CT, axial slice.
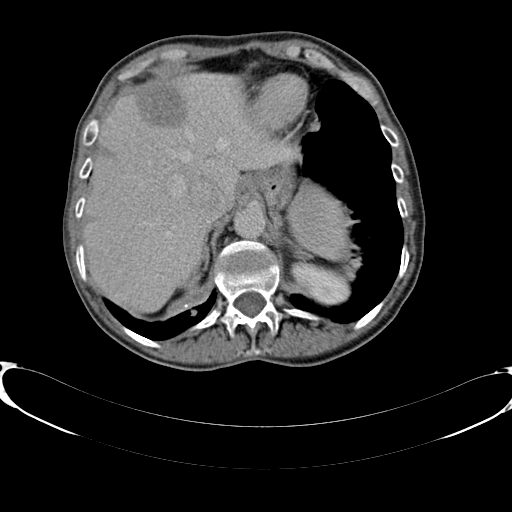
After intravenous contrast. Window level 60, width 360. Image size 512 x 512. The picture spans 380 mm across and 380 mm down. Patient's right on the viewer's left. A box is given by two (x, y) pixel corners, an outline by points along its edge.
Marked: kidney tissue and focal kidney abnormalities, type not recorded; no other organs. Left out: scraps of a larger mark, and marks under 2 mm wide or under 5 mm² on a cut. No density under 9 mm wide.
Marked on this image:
Right kidney (182, 276)-(199, 294). Left kidney tissue: outline (297, 265) (316, 266) (346, 281) (349, 285) (348, 297) (339, 304) (321, 303) (312, 292) (305, 288) (294, 278) (292, 270), cut through its upper pole.
No focal abnormality is marked in either kidney on this image.